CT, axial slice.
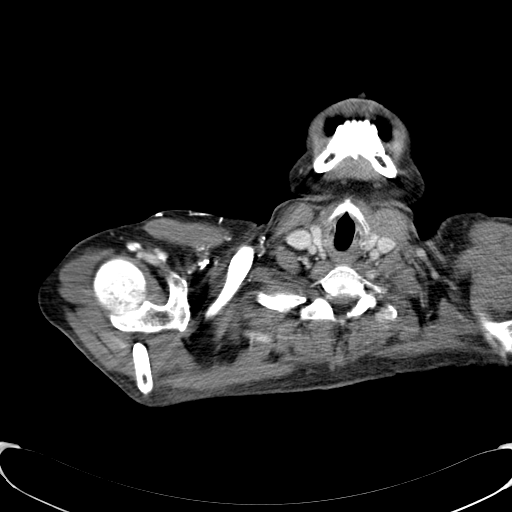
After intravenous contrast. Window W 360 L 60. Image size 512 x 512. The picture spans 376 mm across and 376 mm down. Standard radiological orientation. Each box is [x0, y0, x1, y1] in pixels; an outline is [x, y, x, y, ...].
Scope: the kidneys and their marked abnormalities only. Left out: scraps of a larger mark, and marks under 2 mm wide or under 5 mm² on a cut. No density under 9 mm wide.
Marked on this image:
This slice is roughly 27 cm above the level of the kidneys and shows no kidney.